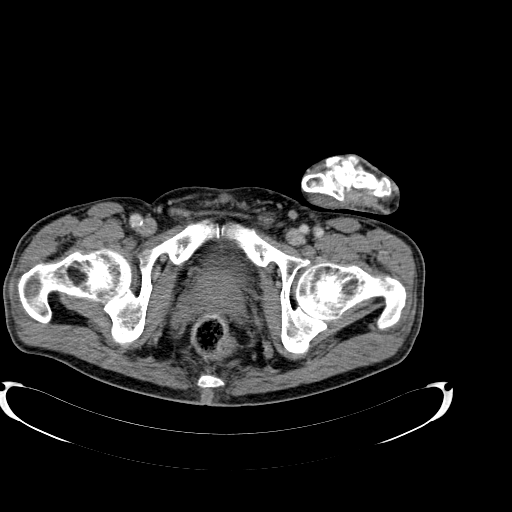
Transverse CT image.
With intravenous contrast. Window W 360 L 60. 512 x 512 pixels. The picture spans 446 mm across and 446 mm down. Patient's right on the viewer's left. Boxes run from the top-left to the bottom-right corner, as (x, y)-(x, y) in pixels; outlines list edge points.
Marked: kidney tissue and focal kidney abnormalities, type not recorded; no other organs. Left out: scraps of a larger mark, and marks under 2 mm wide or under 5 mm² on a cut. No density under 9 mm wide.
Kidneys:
This slice is about 18 cm below the level of the kidneys and shows no kidney.